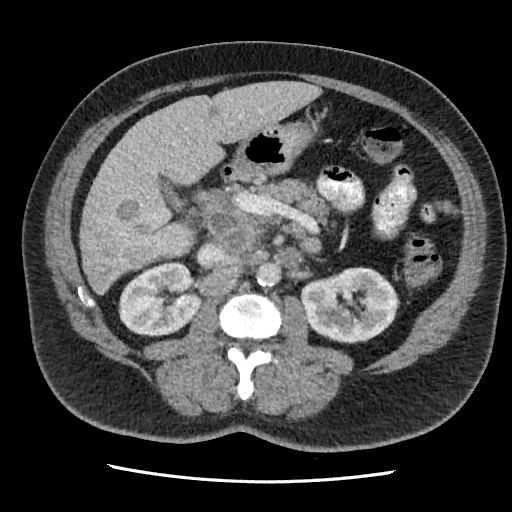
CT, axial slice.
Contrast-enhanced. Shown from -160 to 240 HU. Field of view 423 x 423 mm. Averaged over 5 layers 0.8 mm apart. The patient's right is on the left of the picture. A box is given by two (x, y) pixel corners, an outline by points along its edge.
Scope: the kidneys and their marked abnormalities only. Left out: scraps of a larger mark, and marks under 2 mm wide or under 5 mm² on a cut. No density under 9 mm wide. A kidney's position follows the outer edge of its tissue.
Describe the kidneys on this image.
Right kidney tissue: outline (166, 263) (182, 264) (190, 273) (189, 285) (181, 292) (172, 292) (167, 289) (162, 288) (155, 294) (154, 298) (162, 306) (164, 306) (173, 305) (185, 296) (195, 296) (198, 299) (198, 307) (190, 321) (174, 333) (170, 335) (159, 336) (141, 335) (132, 331) (127, 325) (120, 320) (121, 295) (124, 289) (138, 274) (151, 267), at the level of its interpolar region. Left kidney tissue: outline (351, 268) (371, 269) (385, 277) (391, 283) (396, 291) (399, 305) (394, 320) (390, 327) (387, 328) (384, 332) (375, 336) (373, 339) (367, 341) (357, 343) (344, 343) (330, 339) (318, 333) (312, 328) (303, 304) (302, 294) (304, 288) (308, 284) (336, 277) (345, 270); the slice crosses its interpolar region.
The left kidney has a focal abnormality of 16 x 10 mm, posteromedial part, at (325, 309)-(346, 326); average density 45 HU, lower than the kidney tissue beside it (about 90 HU).
The right kidney shows no marked focal abnormality here.